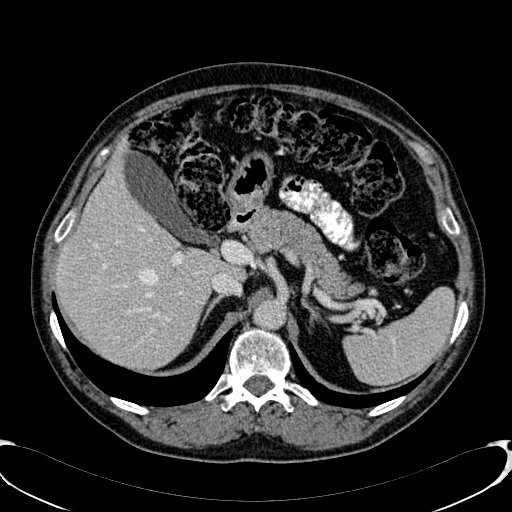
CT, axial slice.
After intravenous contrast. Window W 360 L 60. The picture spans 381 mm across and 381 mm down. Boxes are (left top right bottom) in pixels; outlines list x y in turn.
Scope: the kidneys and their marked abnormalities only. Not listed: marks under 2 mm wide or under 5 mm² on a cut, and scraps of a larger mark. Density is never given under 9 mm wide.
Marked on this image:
The slice lies above the level of the kidneys, by less than 3 cm; no kidney tissue is cut.